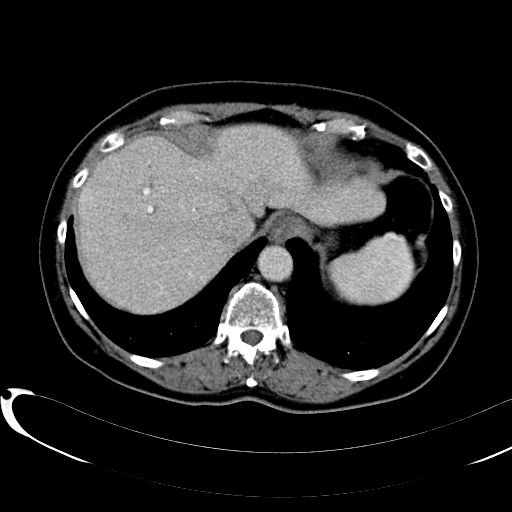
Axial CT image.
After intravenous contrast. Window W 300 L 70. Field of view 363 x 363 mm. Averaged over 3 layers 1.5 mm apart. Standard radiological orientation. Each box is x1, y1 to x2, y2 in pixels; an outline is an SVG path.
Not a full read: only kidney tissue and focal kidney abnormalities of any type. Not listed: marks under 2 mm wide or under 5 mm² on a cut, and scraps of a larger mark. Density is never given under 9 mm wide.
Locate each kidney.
The slice lies above the level of the kidneys, by roughly 3 cm; no kidney tissue is cut.
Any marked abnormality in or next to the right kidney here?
No.
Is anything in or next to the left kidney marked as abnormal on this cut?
No.